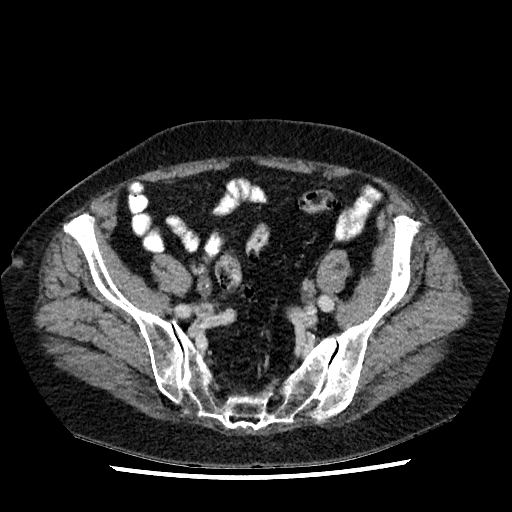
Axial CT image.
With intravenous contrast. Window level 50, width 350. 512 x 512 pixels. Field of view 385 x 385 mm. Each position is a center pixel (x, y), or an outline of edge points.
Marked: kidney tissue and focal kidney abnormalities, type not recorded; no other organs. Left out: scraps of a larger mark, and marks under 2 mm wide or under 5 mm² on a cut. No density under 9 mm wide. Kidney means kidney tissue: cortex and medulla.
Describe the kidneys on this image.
No kidney is on this slice, which lies about 9 cm below the level of the kidneys.